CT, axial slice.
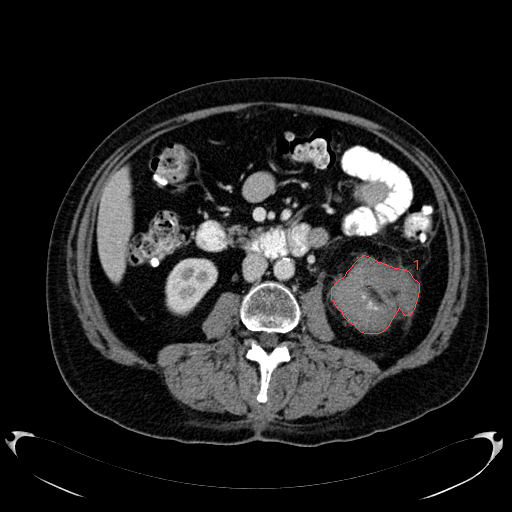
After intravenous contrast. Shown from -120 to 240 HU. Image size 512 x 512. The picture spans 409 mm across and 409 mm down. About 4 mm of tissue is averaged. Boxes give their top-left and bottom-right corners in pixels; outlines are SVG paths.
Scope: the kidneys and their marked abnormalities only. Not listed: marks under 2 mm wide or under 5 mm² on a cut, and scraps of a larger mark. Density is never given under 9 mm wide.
Right kidney tissue: outline M185 259L209 260L217 267L218 278L217 282L205 293L197 305L188 314L180 315L173 313L169 309L168 304L166 303V282L168 281V277L172 270Z, at the level of its lower pole. No left kidney tissue is outlined on this cut, only the focal lesion.
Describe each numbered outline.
1. The left kidney has a focal lesion of 6.9 x 6.1 cm, mean about 50 HU.